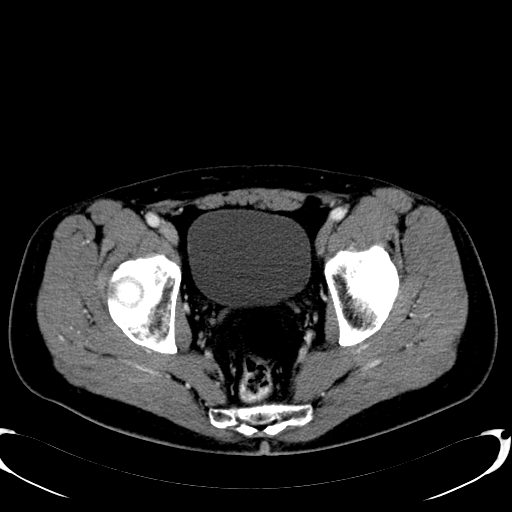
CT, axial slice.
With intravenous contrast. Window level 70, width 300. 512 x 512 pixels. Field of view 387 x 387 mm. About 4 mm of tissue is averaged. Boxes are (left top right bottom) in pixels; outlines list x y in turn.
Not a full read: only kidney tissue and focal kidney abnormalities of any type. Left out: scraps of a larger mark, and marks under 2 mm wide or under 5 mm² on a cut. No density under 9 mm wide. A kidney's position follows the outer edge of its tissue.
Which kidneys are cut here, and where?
No kidney is on this slice, which lies about 19 cm below the level of the kidney.
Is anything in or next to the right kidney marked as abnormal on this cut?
No.
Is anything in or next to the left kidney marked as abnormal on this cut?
No.